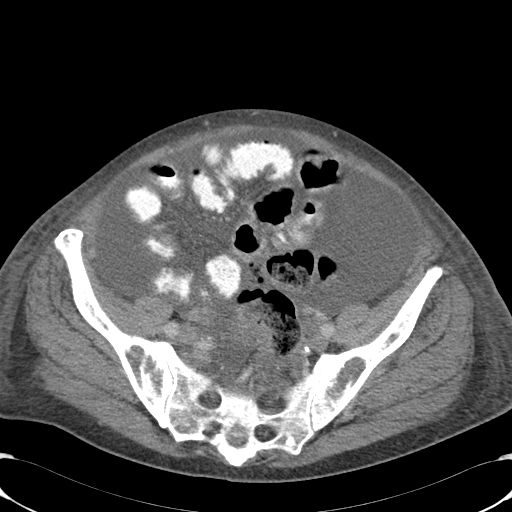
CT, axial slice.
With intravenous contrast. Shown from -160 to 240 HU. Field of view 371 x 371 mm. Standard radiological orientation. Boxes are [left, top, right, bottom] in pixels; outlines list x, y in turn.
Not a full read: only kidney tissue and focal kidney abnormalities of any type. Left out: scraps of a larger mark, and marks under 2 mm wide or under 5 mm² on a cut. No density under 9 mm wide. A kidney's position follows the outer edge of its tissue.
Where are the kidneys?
This slice is about 8 cm below the level of the kidneys and shows no kidney.
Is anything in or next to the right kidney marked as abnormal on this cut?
No.
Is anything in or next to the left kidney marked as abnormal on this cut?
No.